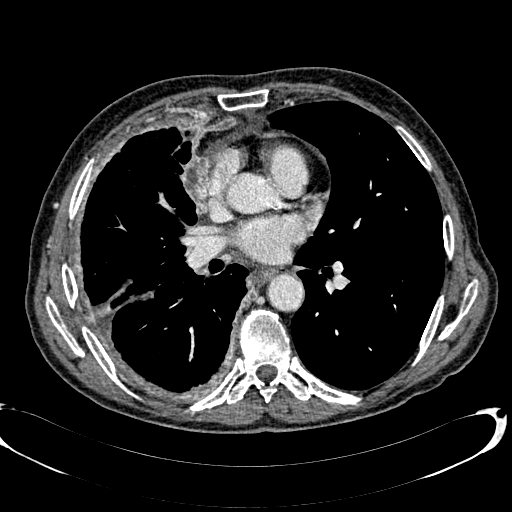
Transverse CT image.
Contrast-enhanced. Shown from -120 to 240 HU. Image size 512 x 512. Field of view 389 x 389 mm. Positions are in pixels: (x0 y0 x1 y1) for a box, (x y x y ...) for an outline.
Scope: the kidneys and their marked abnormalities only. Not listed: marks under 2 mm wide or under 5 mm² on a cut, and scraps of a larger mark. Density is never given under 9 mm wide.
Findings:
This slice is roughly 13 cm above the level of the kidney and shows no kidney.